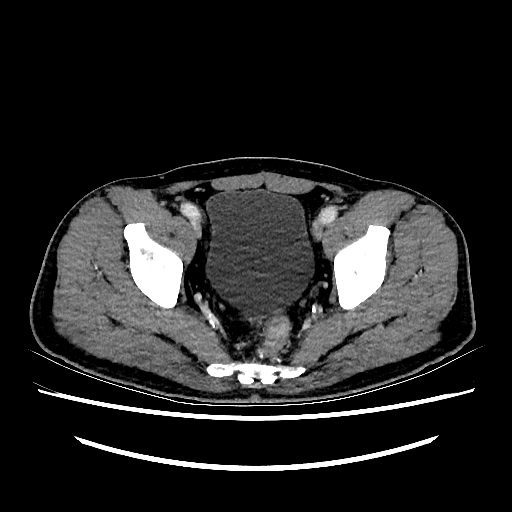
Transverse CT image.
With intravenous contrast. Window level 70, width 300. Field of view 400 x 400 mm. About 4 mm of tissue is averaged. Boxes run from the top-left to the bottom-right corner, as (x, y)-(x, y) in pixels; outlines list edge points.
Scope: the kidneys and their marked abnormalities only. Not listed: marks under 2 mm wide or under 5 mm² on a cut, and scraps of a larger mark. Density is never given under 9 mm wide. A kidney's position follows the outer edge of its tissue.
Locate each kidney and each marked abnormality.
This slice is about 13 cm below the level of the kidneys and shows no kidney.